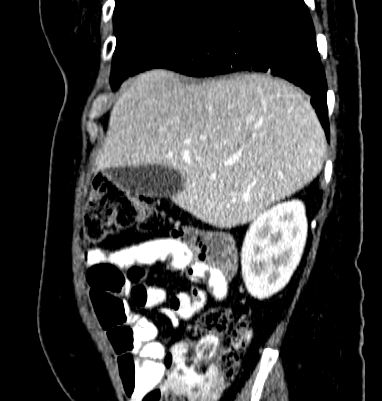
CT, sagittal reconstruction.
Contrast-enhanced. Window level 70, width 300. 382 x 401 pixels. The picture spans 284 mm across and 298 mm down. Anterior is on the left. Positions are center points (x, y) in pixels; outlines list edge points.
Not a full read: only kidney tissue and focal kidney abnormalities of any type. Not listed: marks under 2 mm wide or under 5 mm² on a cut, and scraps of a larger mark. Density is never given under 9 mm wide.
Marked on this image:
Right kidney tissue: outline (288, 200) (299, 200) (304, 204) (305, 214) (307, 216) (308, 222) (307, 239) (305, 241) (304, 250) (301, 254) (299, 264) (297, 265) (291, 278) (288, 281) (288, 284) (279, 292) (268, 298) (264, 298) (261, 300) (252, 296) (246, 288) (244, 276) (242, 274) (242, 246) (244, 244) (246, 232) (249, 229) (250, 224) (253, 222) (253, 220) (261, 212) (264, 212) (269, 208) (273, 208) (276, 204) (280, 204).
The right kidney shows no marked abnormality here.